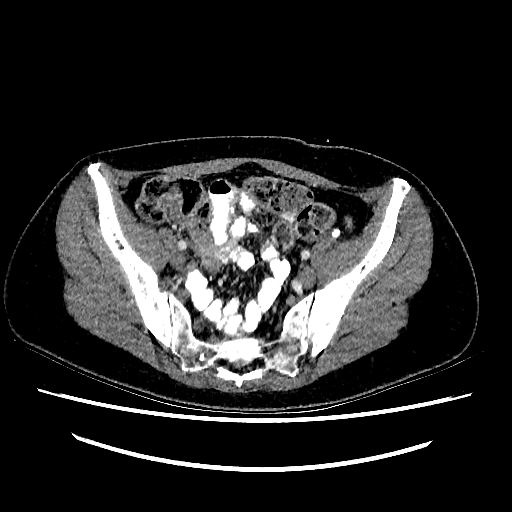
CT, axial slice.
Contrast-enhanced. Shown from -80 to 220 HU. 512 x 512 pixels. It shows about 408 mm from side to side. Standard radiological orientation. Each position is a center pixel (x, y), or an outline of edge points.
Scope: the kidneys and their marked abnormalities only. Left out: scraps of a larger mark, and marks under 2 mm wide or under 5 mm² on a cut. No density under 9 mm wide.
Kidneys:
The slice lies below the level of the kidneys, by roughly 11 cm; no kidney tissue is cut.